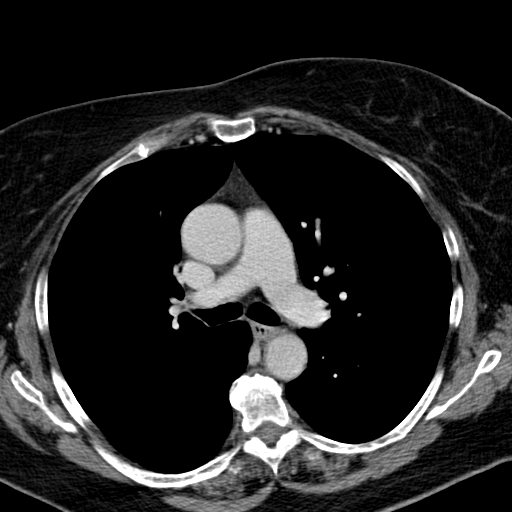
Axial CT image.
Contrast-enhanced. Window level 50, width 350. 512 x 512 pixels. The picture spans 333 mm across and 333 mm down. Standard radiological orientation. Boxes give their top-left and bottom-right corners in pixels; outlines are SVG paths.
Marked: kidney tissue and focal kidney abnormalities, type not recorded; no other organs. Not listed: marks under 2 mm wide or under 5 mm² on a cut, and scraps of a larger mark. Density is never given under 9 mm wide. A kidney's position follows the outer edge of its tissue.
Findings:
No kidney is on this slice, which lies roughly 15 cm above the level of the kidneys.